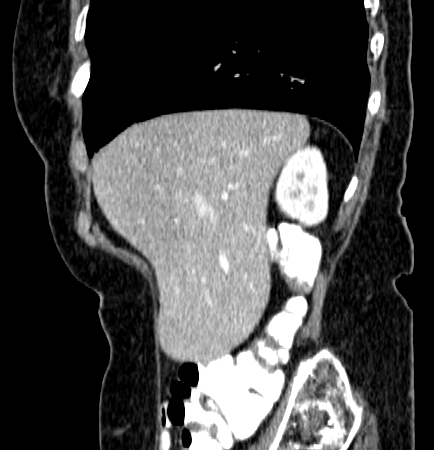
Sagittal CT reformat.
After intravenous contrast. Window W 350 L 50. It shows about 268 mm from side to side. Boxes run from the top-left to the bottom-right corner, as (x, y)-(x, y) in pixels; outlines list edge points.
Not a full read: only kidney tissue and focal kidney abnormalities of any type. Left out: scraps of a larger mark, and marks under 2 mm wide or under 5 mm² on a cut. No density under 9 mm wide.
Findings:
Right kidney (274, 146)-(331, 228).
The right kidney shows no marked focal lesion here.